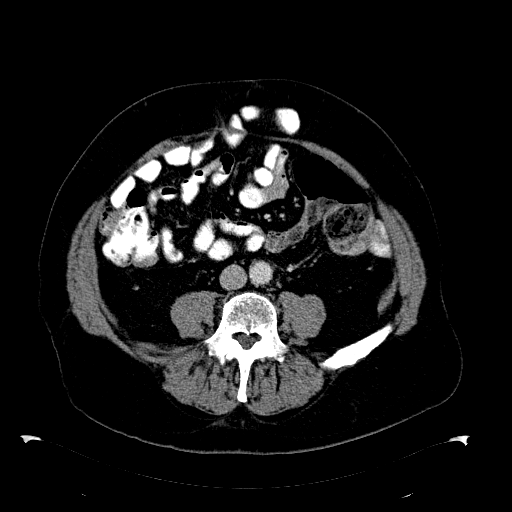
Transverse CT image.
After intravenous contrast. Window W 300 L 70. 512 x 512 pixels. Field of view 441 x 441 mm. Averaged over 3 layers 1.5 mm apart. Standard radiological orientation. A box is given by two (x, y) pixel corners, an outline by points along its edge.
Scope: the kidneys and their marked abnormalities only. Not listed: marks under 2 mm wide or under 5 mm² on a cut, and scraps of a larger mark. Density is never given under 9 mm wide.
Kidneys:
This slice is roughly 4 cm below the level of the kidneys and shows no kidney.